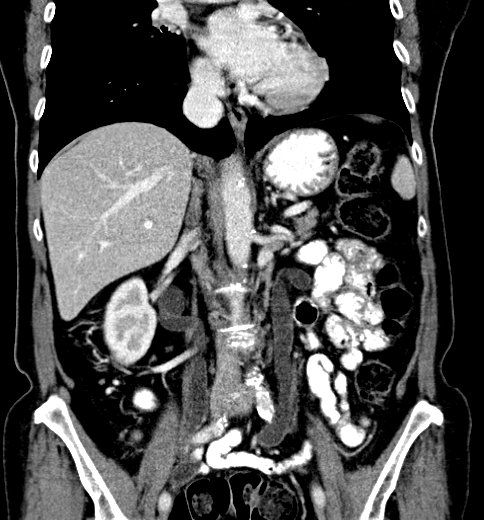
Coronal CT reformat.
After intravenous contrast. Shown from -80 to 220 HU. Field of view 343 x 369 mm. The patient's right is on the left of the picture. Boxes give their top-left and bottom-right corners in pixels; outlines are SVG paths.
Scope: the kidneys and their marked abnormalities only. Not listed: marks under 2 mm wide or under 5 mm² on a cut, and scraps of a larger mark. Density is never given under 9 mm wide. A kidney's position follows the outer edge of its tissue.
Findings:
The right renal parenchyma is at x1=102 y1=275 x2=158 y2=368. No left kidney on this image.
No focal abnormality is recorded in the right kidney on this cut.